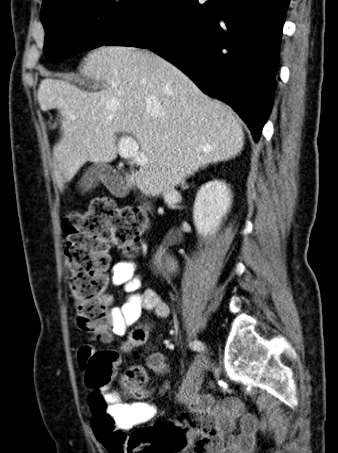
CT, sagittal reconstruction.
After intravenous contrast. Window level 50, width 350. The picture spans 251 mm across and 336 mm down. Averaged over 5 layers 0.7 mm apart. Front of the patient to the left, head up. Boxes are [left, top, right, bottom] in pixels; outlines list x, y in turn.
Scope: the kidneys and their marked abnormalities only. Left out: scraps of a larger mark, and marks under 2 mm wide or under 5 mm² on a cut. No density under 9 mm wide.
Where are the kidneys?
Right kidney tissue: in two parts, outline [159, 253, 164, 253, 167, 257, 173, 259, 177, 263, 178, 270, 175, 273, 165, 273, 163, 271, 163, 266, 158, 262, 158, 254] and outline [215, 179, 223, 181, 228, 185, 232, 199, 230, 202, 228, 212, 216, 231, 208, 238, 203, 238, 199, 235, 196, 228, 194, 220, 194, 205, 199, 189, 207, 182].
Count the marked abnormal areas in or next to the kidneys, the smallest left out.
None.
No focal abnormality is marked in the right kidney on this image.